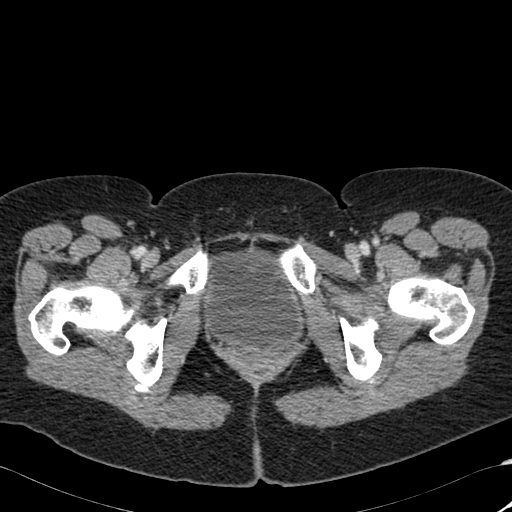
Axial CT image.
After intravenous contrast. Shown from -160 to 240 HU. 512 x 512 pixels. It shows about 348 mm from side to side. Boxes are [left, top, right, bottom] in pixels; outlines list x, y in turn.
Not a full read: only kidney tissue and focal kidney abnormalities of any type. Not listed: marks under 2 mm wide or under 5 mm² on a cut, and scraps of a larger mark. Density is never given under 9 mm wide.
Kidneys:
This slice is about 16 cm below the level of the kidneys and shows no kidney.